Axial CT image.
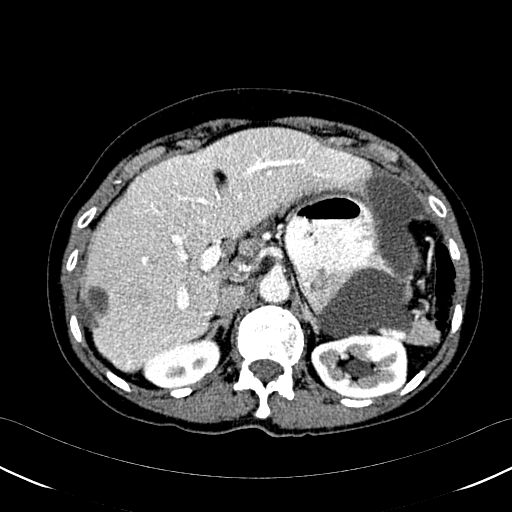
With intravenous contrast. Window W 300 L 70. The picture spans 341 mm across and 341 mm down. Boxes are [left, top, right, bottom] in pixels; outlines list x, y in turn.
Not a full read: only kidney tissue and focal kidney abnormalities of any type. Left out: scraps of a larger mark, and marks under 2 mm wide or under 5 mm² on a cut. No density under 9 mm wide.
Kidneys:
Right kidney tissue: [143, 339, 222, 390]; the slice crosses its upper pole. The left renal parenchyma is at [309, 333, 408, 400].
No lesion is recorded in either kidney on this cut.